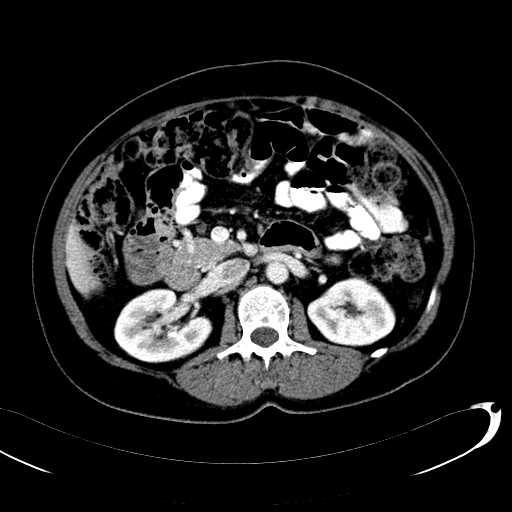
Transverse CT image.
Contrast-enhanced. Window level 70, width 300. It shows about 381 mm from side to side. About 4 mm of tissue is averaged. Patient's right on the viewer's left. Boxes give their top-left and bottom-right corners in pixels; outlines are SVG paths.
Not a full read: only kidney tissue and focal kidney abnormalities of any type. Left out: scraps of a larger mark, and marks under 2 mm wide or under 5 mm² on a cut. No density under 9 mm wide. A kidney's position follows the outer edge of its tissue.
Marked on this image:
The right renal parenchyma is at x1=112 y1=287 x2=213 y2=363; the slice crosses its middle third. Left kidney x1=305 y1=276 x2=397 y2=347.
No focal abnormality is marked in either kidney on this image.